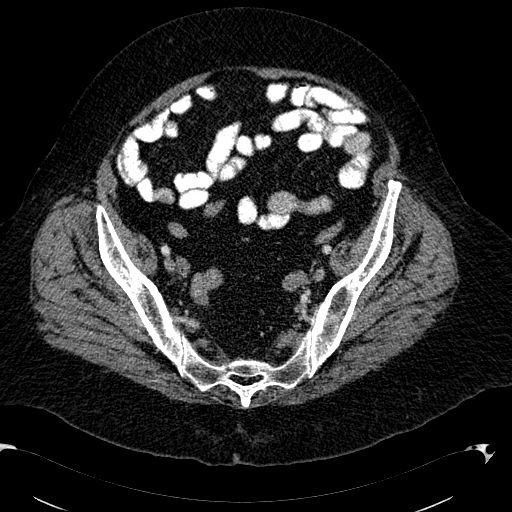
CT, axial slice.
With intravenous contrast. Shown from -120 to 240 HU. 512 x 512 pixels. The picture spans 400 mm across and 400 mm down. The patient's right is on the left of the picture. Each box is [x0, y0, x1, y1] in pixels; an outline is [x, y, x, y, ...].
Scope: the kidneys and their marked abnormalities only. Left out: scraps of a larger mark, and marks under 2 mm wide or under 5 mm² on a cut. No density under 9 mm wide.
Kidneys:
This slice is roughly 11 cm below the level of the kidneys and shows no kidney.